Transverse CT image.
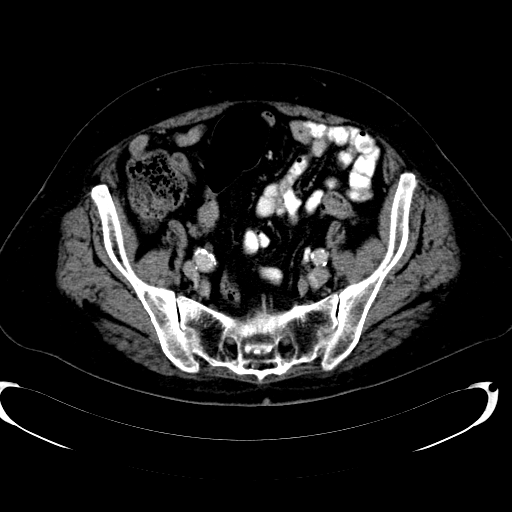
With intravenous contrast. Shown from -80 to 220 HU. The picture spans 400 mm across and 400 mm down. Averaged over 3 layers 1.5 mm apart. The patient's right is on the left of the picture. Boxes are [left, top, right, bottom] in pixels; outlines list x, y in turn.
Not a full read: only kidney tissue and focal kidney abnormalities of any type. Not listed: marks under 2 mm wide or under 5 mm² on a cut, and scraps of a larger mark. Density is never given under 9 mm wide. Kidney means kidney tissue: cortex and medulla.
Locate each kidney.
The slice lies below the level of the kidneys, by about 6 cm; no kidney tissue is cut.
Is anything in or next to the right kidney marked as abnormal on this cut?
No.
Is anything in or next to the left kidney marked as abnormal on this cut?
No.